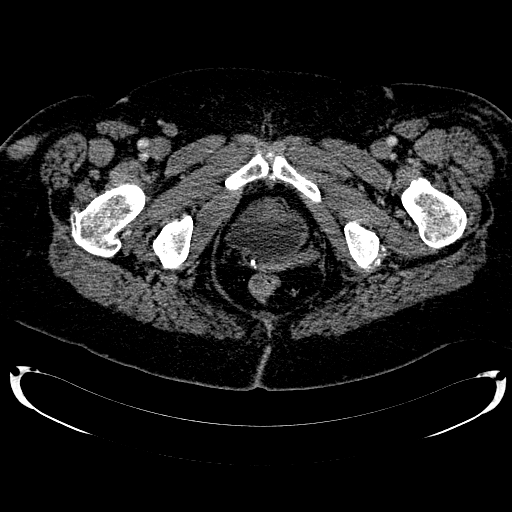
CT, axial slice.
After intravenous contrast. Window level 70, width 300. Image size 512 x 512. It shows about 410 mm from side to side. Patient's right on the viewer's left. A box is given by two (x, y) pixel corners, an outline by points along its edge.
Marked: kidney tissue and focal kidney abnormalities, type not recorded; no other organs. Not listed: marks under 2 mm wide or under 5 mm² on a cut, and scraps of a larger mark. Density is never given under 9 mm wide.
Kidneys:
The slice lies below the level of the kidney, by roughly 19 cm; no kidney tissue is cut.